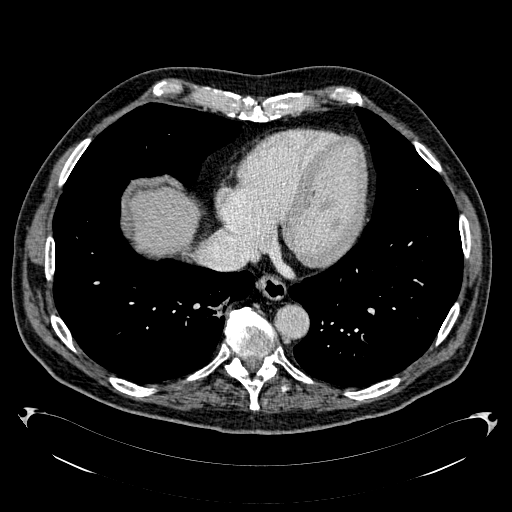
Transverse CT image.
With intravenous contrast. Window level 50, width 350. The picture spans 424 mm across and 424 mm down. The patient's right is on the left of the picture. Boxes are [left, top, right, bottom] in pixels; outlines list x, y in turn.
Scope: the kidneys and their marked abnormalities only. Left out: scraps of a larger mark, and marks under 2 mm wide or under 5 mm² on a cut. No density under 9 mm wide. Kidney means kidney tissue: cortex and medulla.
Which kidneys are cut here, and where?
This slice is about 8 cm above the level of the kidney and shows no kidney.
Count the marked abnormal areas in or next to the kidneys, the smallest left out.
None.